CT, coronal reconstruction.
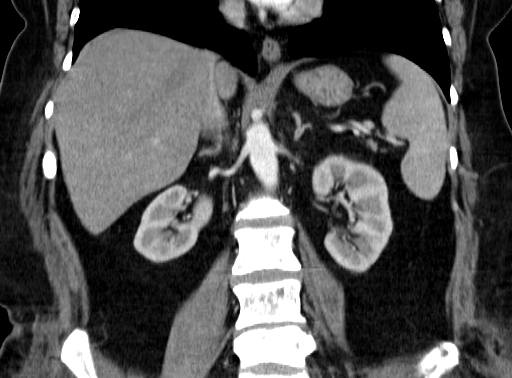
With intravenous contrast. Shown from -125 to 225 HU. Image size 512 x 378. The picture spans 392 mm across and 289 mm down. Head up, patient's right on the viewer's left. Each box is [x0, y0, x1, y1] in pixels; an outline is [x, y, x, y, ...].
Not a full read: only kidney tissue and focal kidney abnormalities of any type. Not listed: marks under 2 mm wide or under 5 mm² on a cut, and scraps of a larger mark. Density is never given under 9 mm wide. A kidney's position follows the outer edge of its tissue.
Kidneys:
Right kidney tissue: [132, 184, 215, 264]. The left renal parenchyma is at [310, 153, 395, 274].
No focal abnormality is marked in either kidney on this image.